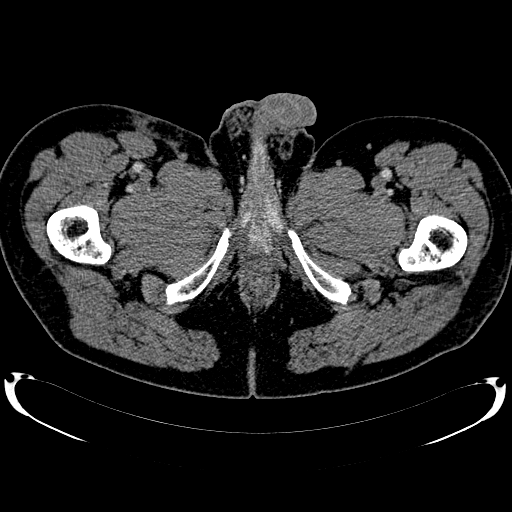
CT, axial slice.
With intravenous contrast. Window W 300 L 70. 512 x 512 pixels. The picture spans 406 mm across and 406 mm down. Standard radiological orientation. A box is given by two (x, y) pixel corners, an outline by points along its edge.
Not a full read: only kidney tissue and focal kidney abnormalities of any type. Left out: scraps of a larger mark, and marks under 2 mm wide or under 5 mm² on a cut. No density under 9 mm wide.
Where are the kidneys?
No kidney is on this slice, which lies about 25 cm below the level of the kidneys.
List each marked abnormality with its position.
None.